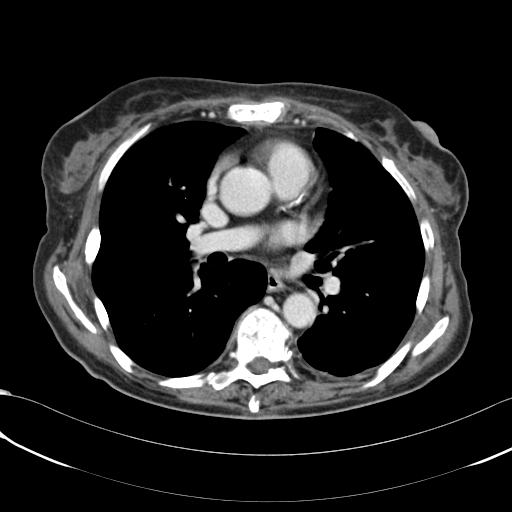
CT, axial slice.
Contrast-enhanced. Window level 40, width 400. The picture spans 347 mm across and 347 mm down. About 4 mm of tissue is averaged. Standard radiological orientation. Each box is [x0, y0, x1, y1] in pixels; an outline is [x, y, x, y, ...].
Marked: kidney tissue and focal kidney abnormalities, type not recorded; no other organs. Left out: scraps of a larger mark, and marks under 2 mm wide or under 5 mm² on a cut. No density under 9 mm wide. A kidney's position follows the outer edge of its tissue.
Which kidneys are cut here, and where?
No kidney is on this slice, which lies about 10 cm above the level of the kidneys.
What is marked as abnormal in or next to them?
None.